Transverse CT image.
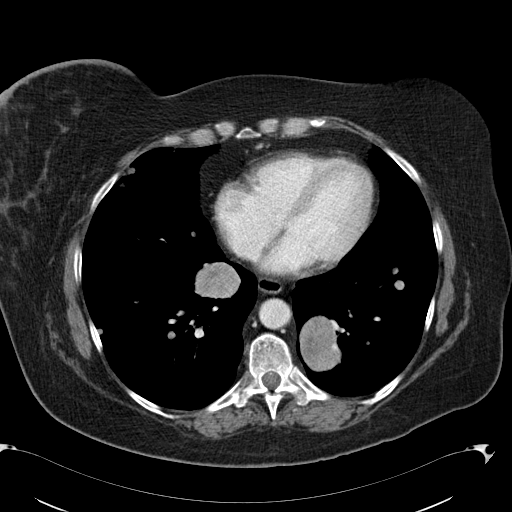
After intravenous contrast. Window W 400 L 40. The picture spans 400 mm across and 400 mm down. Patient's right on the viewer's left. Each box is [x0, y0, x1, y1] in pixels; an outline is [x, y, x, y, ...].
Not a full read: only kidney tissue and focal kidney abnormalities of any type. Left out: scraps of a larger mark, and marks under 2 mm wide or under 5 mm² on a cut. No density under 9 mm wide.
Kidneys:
The slice lies above the level of the kidneys, by about 7 cm; no kidney tissue is cut.